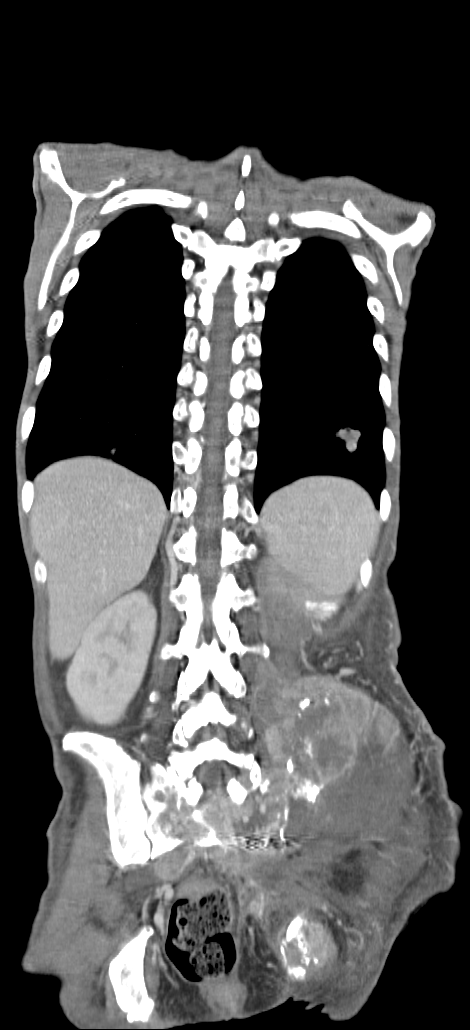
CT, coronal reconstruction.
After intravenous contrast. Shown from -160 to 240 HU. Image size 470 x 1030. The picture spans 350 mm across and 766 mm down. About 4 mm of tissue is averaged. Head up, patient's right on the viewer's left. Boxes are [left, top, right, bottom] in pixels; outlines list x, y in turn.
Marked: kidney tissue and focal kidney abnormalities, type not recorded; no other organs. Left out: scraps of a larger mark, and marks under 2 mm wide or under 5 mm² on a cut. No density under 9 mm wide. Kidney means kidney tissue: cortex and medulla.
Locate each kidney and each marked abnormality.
Right kidney tissue: outline [133, 592, 141, 592, 147, 595, 147, 597, 153, 605, 153, 608, 156, 611, 156, 627, 149, 652, 148, 663, 146, 666, 144, 676, 138, 687, 138, 691, 132, 695, 126, 707, 123, 709, 123, 712, 119, 715, 119, 719, 115, 720, 112, 724, 98, 723, 96, 721, 92, 721, 90, 718, 82, 715, 78, 711, 75, 701, 68, 689, 68, 672, 73, 663, 78, 648, 82, 642, 81, 639, 83, 638, 84, 633, 90, 624, 109, 605, 115, 603, 122, 597]. The left kidney is not seen on this cut.
No focal abnormality is marked in the right kidney on this image.